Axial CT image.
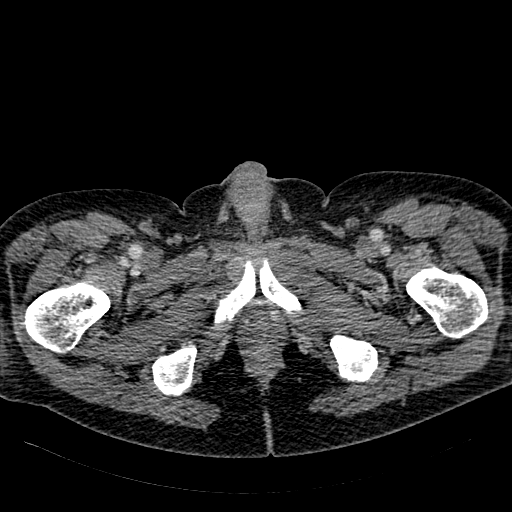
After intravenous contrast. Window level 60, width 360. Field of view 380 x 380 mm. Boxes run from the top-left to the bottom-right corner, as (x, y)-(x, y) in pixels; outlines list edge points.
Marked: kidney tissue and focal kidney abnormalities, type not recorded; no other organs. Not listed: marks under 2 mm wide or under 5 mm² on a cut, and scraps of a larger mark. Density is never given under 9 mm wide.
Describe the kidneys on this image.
This slice is roughly 21 cm below the level of the kidneys and shows no kidney.